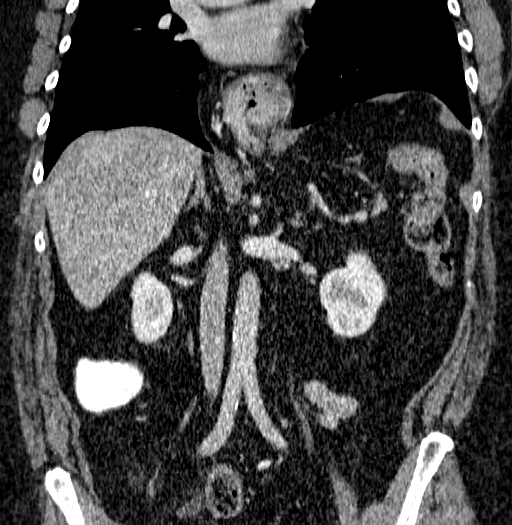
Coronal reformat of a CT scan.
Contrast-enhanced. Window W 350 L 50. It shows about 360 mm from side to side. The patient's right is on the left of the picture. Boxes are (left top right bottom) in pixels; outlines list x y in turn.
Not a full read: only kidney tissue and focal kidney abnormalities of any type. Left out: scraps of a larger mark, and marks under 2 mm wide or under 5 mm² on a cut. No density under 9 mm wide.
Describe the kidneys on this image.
Right kidney (130 271 175 348). The left renal parenchyma is at (318 250 387 339).
No focal abnormality is marked in either kidney on this image.